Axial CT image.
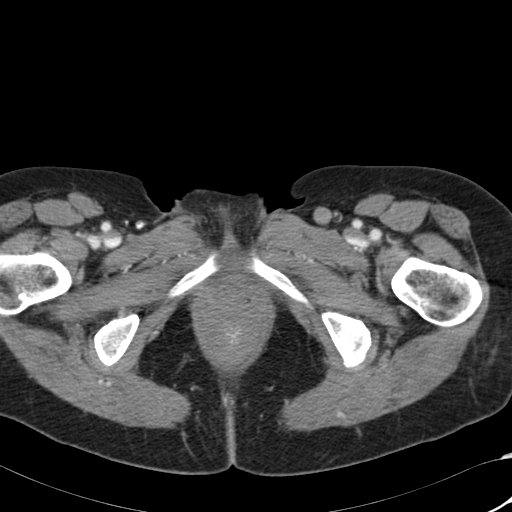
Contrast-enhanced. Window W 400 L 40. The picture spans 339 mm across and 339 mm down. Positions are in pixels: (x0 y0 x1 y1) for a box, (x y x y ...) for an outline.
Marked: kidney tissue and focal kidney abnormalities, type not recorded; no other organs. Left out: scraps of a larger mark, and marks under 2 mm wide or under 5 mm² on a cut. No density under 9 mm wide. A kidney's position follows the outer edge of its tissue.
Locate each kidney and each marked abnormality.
This slice is about 21 cm below the level of the kidney and shows no kidney.